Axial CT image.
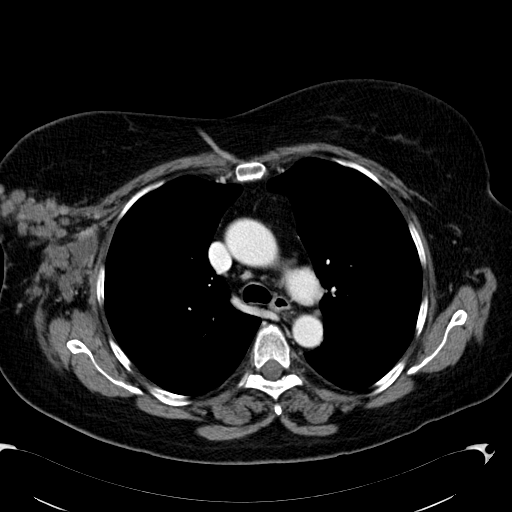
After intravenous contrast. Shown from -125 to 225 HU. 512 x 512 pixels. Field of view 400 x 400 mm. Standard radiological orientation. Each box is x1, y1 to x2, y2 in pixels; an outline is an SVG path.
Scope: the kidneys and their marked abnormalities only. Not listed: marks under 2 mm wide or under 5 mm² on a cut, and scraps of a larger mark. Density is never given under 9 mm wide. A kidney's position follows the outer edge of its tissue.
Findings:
This slice is about 16 cm above the level of the kidneys and shows no kidney.